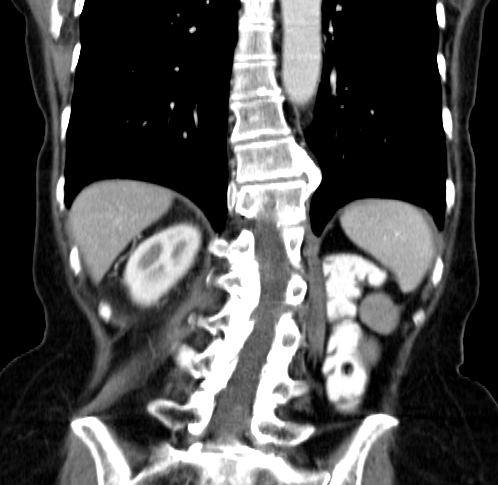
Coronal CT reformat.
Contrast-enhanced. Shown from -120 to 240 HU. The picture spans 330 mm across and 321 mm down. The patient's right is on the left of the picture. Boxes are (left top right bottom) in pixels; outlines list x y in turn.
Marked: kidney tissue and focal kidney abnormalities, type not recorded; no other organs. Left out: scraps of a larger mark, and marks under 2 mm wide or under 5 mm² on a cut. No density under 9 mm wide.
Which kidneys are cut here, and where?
The right renal parenchyma is at (122 221 203 306). No left kidney on this image.
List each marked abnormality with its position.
None to list on this cut.